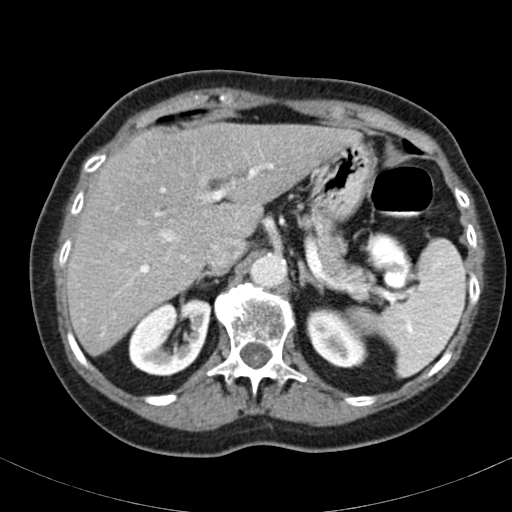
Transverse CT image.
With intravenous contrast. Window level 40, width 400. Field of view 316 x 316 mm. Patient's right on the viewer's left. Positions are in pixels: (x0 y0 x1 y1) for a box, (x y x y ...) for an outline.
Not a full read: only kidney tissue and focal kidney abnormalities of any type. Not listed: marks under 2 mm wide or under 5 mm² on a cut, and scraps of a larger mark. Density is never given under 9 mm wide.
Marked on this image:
Right kidney tissue: (128 298 212 378). Left kidney tissue: (306 309 367 369), cut through its upper pole.
No focal abnormality is recorded in either kidney on this cut.